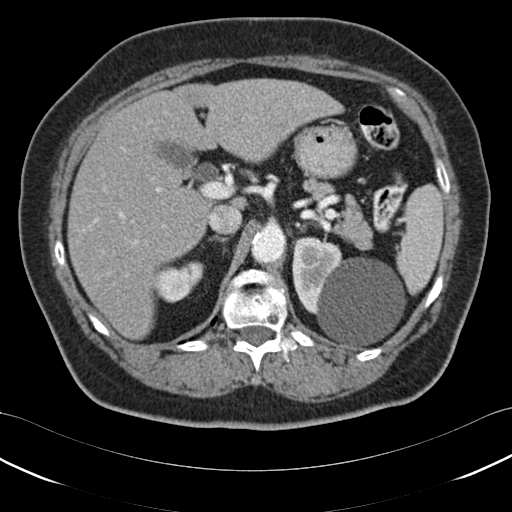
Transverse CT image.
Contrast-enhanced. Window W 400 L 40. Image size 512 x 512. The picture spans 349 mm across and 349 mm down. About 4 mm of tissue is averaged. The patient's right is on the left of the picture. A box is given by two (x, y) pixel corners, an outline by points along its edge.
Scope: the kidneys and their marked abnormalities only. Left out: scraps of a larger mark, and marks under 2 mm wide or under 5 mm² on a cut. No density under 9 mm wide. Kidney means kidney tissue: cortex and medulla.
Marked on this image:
Right kidney tissue: (156, 262)-(204, 303); the slice crosses its upper third. Left kidney tissue: outline (300, 239) (317, 239) (321, 242) (327, 242) (335, 245) (339, 249) (341, 259) (340, 259) (343, 261) (326, 278) (317, 301) (315, 313) (309, 311) (302, 303) (296, 292) (293, 282) (293, 255) (296, 242).
Focal abnormality of the left kidney, 63 x 58 mm, outline (357, 257) (365, 259) (377, 259) (388, 265) (400, 279) (404, 294) (403, 317) (387, 337) (371, 345) (348, 345) (342, 342) (334, 341) (325, 334) (317, 321) (317, 300) (326, 277) (344, 260) (353, 259); about 5 HU inside, near water density, hypodense to the adjacent parenchyma (120 HU).
No focal abnormality is recorded in the right kidney on this cut.